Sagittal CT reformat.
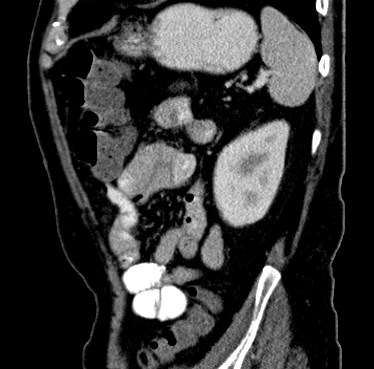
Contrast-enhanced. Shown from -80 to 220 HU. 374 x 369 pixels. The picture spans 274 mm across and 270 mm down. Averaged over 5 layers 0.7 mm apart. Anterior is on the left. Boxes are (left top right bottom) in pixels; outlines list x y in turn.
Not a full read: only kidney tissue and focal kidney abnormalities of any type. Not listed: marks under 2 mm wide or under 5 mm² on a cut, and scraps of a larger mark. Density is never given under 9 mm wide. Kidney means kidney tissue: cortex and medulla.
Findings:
Left kidney tissue: outline (281 121 289 124 290 126 285 152 283 174 279 181 279 186 275 192 276 196 273 199 272 204 264 217 258 222 243 226 230 225 218 212 216 203 213 199 213 178 218 158 224 148 241 135 265 124).
The left kidney shows no marked focal lesion here.